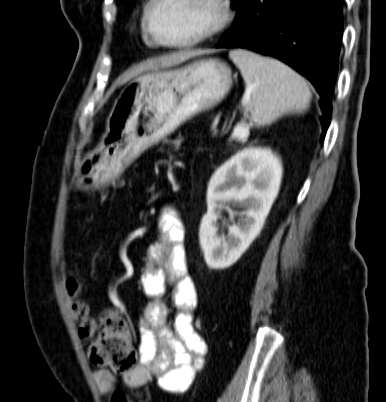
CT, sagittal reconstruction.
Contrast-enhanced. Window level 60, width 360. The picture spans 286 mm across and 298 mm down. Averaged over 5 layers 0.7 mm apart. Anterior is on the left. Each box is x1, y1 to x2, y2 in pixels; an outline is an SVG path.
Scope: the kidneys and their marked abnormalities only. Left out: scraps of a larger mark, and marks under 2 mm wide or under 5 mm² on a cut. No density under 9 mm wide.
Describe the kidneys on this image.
The left renal parenchyma is at x1=197 y1=144 x2=284 y2=272.
Left renal focal lesion, at x1=237 y1=205 x2=249 y2=211; only its edge is cut here.